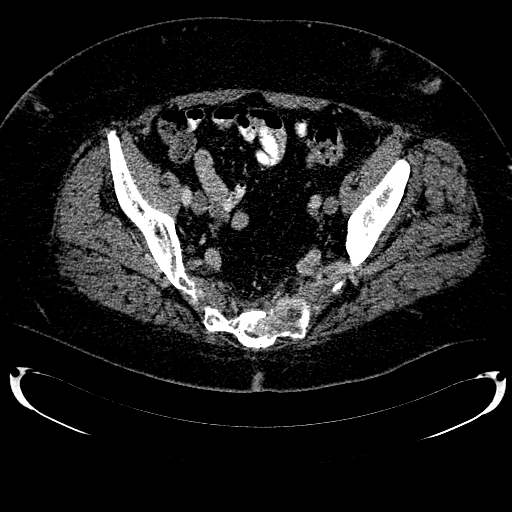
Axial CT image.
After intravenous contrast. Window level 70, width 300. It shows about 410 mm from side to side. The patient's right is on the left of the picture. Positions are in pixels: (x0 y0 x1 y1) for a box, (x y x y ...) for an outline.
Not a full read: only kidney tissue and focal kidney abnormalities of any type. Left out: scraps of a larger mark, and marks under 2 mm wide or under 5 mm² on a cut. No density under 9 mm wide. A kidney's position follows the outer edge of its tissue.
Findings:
This slice is roughly 10 cm below the level of the kidney and shows no kidney.